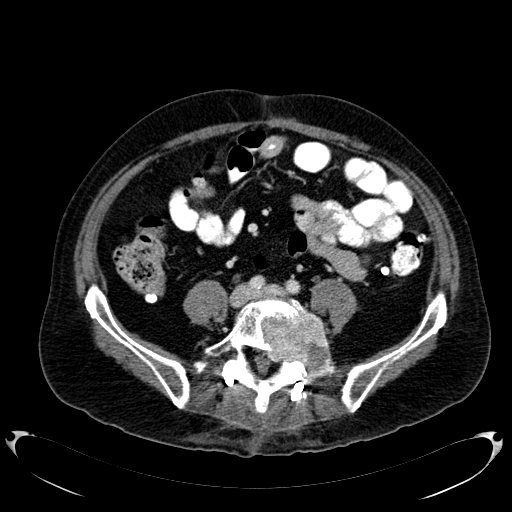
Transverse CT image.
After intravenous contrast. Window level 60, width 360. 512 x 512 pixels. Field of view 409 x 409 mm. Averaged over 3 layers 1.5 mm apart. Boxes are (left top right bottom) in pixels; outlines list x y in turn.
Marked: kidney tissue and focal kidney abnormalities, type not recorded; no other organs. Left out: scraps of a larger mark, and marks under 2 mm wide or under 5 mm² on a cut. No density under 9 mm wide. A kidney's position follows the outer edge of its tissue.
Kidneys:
The slice lies below the level of the kidneys, by roughly 5 cm; no kidney tissue is cut.